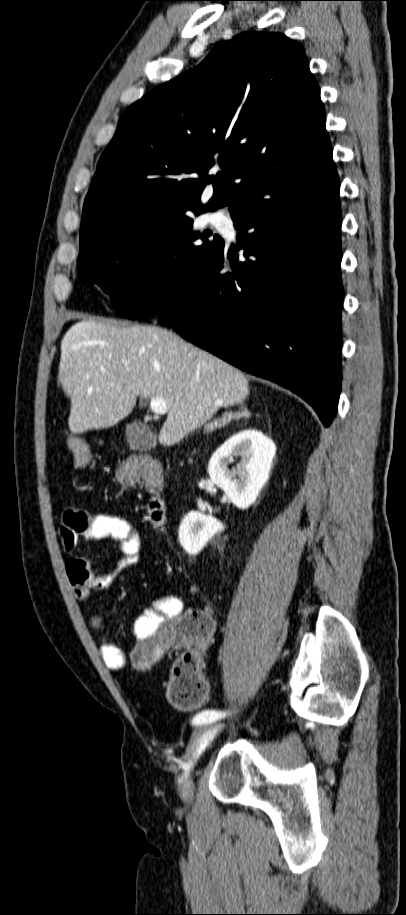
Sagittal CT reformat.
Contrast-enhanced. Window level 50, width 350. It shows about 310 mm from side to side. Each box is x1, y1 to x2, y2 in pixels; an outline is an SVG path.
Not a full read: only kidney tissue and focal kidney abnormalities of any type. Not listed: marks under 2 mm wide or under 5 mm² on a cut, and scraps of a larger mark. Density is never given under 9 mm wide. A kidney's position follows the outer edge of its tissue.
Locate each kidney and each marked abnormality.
Right kidney tissue: in two parts, outline M191 511H205L207 513H211L214 517L222 521L225 525L224 532H222L218 536H215L196 556H189L183 550L179 540L180 523L183 517Z and outline M247 428L261 430L272 440L275 444V459L273 461V466L268 481L262 491L260 492L259 497L255 503L247 509H238L228 499L225 492L212 481L209 475L208 466L214 452L220 446H222L235 434Z.
No focal abnormality is marked in the right kidney on this image.